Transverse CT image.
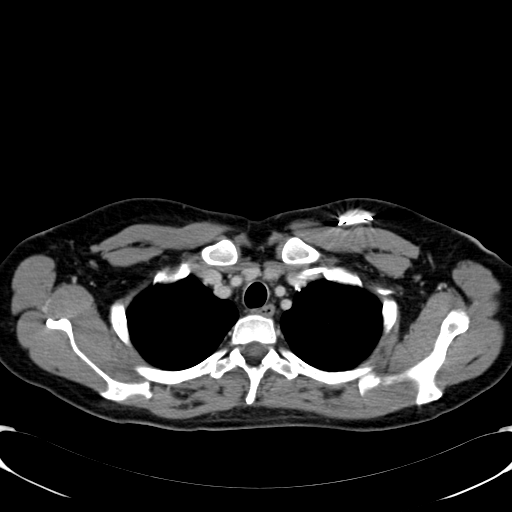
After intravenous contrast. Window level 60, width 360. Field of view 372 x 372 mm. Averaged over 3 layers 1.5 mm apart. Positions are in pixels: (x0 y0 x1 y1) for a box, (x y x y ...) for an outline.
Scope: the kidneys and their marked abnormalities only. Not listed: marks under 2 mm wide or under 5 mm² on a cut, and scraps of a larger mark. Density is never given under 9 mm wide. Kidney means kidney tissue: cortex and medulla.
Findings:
This slice is about 19 cm above the level of the kidneys and shows no kidney.